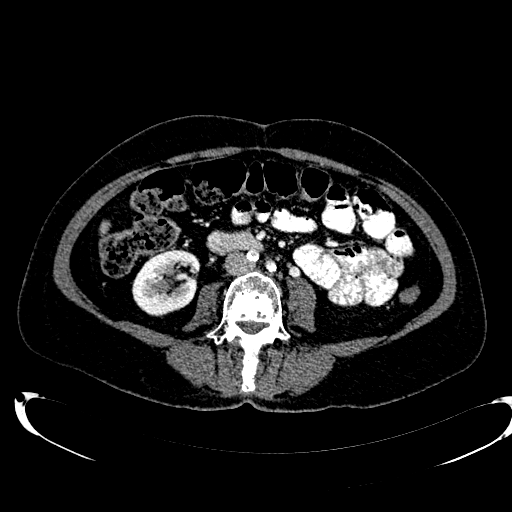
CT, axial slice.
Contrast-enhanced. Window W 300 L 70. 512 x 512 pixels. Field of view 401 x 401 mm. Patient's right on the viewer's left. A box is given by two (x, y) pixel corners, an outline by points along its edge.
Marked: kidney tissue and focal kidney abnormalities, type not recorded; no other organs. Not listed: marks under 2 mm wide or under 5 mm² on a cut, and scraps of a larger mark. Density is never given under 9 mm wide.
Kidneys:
Right kidney tissue: (131, 249)-(201, 317). The left kidney ends at about this level.
No focal abnormality is marked in the right kidney on this image.